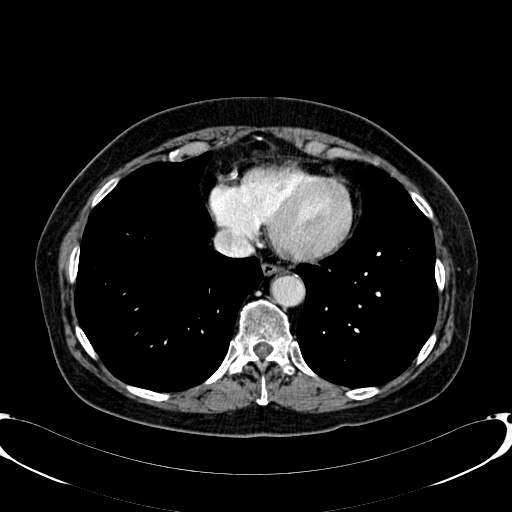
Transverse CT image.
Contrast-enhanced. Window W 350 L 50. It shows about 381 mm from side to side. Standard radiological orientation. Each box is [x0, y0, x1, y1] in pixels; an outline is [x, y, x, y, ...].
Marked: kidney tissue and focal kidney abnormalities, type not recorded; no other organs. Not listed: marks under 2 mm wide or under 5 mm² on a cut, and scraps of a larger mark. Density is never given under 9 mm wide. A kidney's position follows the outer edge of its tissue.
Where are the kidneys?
No kidney is on this slice, which lies roughly 5 cm above the level of the kidney.
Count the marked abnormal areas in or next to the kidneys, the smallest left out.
None.